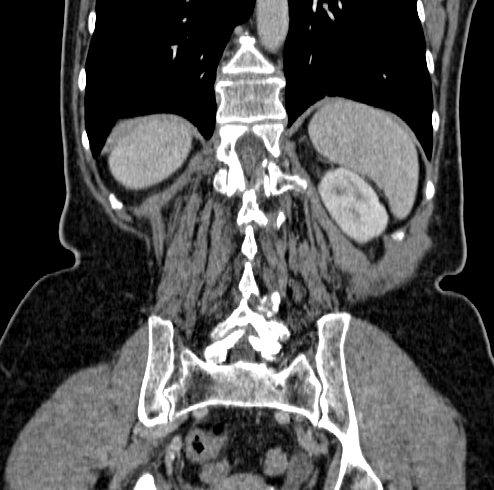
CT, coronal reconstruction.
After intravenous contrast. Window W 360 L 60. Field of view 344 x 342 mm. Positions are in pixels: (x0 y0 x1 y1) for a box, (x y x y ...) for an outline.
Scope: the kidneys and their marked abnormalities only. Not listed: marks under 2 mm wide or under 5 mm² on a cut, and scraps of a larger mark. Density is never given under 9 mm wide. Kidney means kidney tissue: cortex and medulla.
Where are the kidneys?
The right kidney is not seen on this cut. The left renal parenchyma is at (318 166 389 243).
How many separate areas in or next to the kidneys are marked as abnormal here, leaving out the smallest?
None.
The left kidney shows no marked abnormality here.